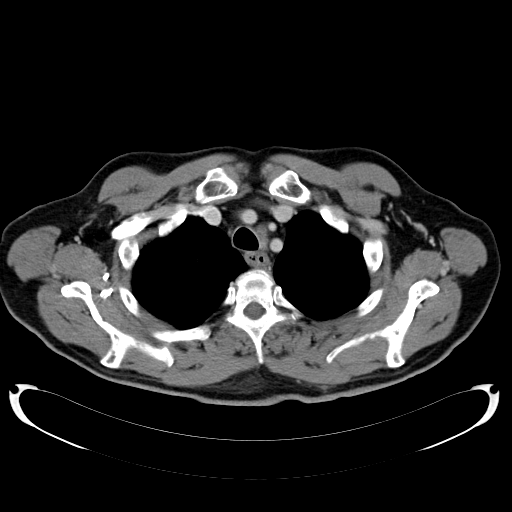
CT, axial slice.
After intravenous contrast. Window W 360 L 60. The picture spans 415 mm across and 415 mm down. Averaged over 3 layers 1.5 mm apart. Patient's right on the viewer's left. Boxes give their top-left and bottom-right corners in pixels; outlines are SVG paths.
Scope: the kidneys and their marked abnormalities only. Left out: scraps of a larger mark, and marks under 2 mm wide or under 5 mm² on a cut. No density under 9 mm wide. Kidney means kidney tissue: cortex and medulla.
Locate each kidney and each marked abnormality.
No kidney is on this slice, which lies roughly 21 cm above the level of the kidneys.